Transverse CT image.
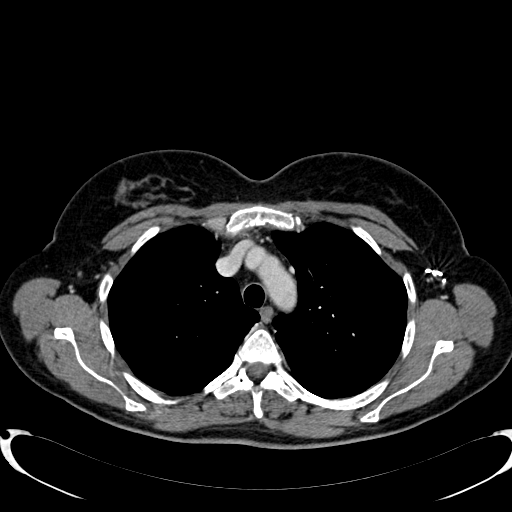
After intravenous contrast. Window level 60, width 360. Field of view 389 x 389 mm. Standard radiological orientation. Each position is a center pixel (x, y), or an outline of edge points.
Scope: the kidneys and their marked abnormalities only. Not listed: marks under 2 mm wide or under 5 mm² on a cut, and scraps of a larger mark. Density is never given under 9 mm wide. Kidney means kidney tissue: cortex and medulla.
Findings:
No kidney is on this slice, which lies about 19 cm above the level of the kidneys.